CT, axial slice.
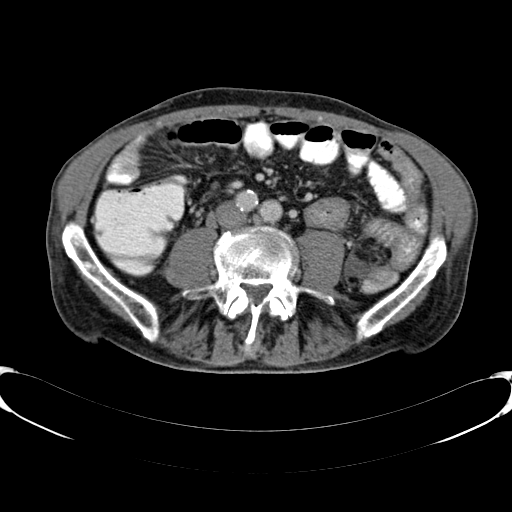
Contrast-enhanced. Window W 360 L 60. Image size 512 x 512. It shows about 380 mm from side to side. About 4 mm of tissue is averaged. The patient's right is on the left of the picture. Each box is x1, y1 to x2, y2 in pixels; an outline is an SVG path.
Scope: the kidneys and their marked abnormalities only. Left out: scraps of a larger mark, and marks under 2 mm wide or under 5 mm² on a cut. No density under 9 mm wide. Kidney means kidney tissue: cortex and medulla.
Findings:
No kidney is on this slice, which lies about 5 cm below the level of the kidneys.